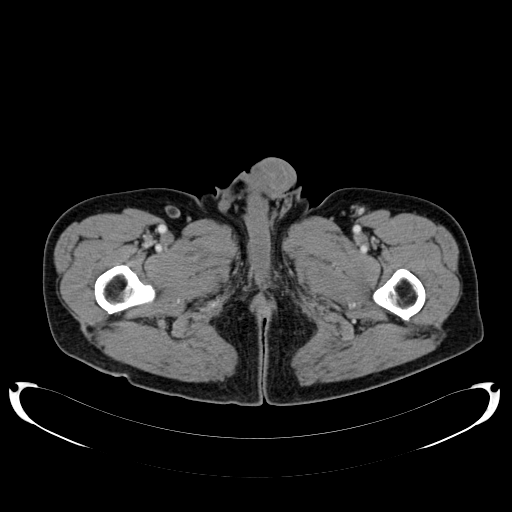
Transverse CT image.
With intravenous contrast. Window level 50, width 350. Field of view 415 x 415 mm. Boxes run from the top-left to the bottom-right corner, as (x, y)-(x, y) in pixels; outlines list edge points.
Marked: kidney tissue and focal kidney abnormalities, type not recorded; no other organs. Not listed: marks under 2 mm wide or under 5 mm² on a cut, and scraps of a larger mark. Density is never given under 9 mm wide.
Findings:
No kidney is on this slice, which lies roughly 26 cm below the level of the kidneys.